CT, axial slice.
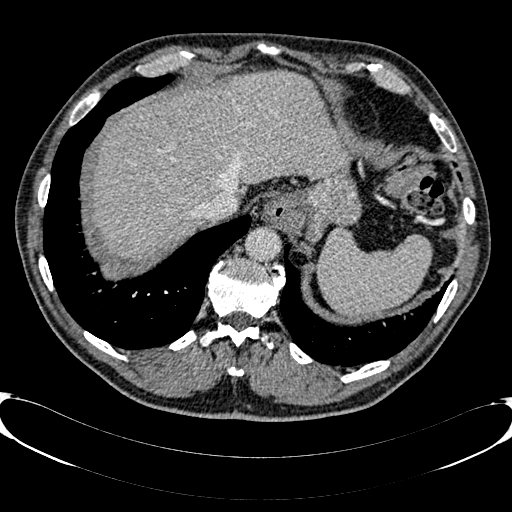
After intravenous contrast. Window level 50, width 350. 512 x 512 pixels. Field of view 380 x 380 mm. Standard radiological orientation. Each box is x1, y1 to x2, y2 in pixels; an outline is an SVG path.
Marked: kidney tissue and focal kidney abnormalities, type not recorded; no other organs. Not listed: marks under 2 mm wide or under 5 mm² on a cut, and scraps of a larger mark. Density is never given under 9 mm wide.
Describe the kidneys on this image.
No kidney is on this slice, which lies about 4 cm above the level of the kidneys.